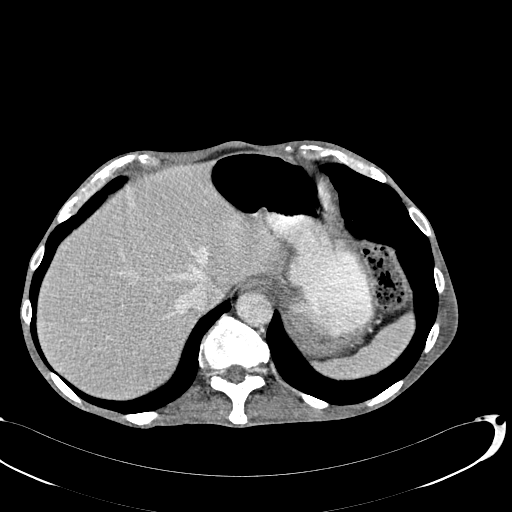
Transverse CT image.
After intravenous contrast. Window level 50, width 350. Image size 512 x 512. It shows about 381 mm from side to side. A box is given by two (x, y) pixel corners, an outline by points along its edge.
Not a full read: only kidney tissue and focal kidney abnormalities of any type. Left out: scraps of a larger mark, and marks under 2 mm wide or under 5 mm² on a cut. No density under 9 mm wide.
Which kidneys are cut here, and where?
The slice lies above the level of the kidney, by about 8 cm; no kidney tissue is cut.
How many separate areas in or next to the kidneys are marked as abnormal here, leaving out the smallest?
None.